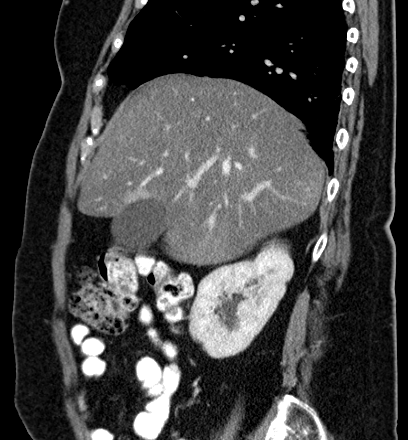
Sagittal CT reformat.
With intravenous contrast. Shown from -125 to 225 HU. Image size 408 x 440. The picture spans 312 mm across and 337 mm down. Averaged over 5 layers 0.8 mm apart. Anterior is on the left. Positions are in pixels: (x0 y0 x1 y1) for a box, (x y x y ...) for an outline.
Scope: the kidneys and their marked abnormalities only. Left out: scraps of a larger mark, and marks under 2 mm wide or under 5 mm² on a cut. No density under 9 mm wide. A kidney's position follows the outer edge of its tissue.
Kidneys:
Right kidney tissue: (188 241 296 361).
No lesion is recorded in the right kidney on this cut.